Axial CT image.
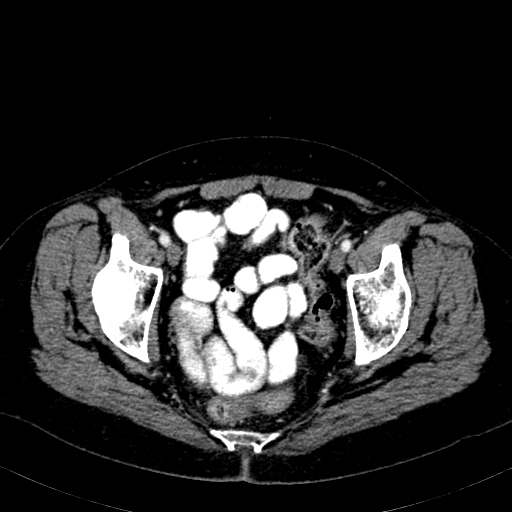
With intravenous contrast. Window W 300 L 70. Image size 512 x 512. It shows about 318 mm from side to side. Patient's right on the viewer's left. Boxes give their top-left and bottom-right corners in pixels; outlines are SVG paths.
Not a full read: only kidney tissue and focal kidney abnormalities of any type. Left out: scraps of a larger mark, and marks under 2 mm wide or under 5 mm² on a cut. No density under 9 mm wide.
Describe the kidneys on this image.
The slice lies below the level of the kidneys, by about 16 cm; no kidney tissue is cut.